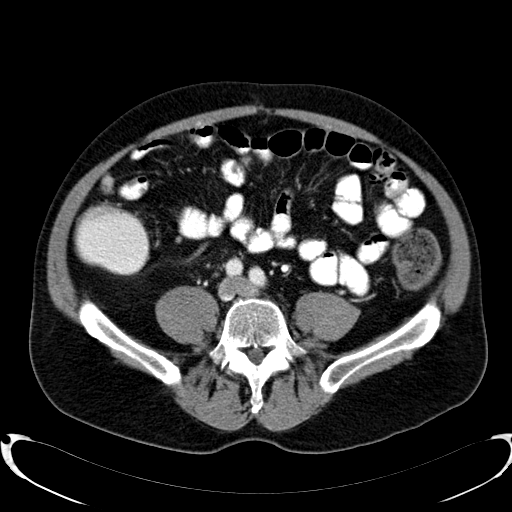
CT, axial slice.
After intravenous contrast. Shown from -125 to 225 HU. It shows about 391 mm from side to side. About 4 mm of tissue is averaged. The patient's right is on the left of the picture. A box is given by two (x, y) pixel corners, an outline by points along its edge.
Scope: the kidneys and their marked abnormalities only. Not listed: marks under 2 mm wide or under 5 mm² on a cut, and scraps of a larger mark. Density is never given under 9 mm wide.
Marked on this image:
This slice is roughly 3 cm below the level of the kidney and shows no kidney.